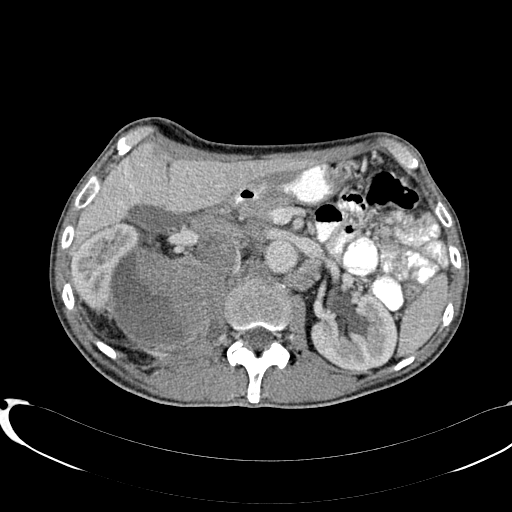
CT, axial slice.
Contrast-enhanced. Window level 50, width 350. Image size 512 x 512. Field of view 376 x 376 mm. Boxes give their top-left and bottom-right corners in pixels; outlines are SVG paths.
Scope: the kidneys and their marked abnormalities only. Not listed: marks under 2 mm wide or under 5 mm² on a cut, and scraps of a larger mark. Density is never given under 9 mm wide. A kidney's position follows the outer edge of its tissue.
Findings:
Right kidney x1=69 y1=221 x2=141 y2=311. The left renal parenchyma is at x1=309 y1=294 x2=399 y2=374, at the level of its middle third.
No focal abnormality is recorded in either kidney on this cut.